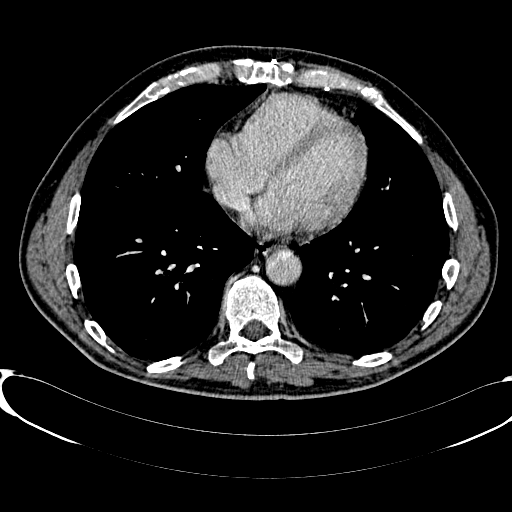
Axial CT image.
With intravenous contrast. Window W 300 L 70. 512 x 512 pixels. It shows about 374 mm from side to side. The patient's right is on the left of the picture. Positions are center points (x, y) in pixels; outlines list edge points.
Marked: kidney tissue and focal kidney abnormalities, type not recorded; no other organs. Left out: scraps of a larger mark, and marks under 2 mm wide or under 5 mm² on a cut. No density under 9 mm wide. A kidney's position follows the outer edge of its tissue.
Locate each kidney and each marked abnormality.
This slice is about 8 cm above the level of the kidneys and shows no kidney.